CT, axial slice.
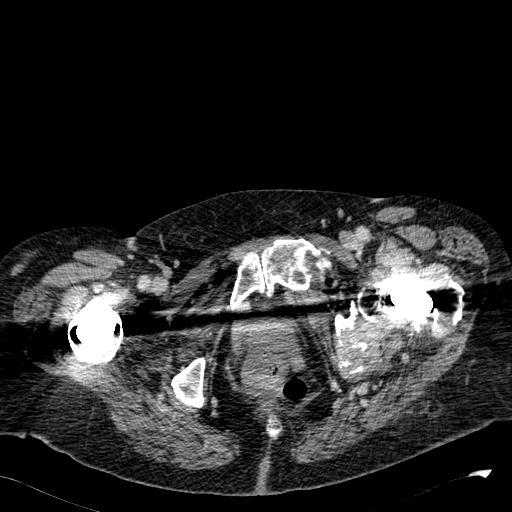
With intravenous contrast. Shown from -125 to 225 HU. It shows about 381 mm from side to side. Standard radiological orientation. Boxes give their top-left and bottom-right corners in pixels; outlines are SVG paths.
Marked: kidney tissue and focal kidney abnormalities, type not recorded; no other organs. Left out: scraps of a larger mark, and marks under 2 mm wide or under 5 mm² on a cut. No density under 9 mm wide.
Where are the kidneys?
No kidney is on this slice, which lies about 17 cm below the level of the kidneys.
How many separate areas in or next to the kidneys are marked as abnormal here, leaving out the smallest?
None.